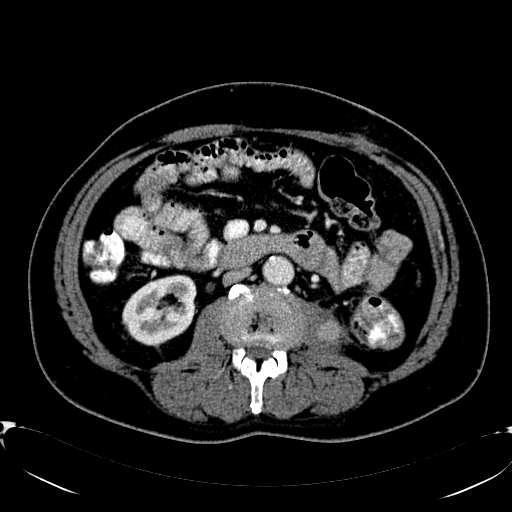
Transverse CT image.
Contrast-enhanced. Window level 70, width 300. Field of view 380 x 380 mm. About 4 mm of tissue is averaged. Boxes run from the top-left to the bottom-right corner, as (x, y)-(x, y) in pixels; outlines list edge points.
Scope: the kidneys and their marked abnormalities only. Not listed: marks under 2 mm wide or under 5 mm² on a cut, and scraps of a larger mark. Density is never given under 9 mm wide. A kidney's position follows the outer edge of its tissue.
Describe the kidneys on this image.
Right kidney tissue: (122, 274)-(198, 346). The left renal fossa holds no kidney.
The right kidney shows no marked focal abnormality here.